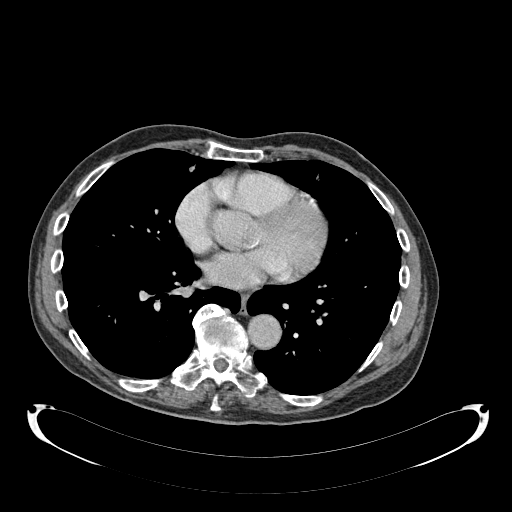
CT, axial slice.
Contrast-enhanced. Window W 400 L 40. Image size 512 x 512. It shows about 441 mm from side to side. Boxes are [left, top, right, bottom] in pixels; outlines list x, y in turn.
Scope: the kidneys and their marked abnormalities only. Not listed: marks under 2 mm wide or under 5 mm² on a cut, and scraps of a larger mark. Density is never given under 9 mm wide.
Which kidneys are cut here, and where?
No kidney is on this slice, which lies about 9 cm above the level of the kidneys.
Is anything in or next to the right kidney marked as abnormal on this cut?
No.
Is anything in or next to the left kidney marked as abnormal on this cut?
No.